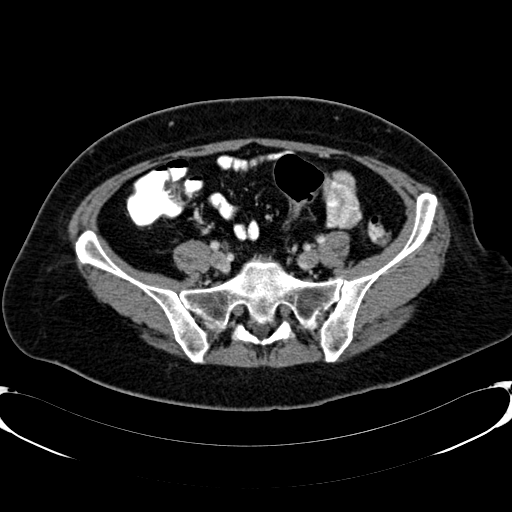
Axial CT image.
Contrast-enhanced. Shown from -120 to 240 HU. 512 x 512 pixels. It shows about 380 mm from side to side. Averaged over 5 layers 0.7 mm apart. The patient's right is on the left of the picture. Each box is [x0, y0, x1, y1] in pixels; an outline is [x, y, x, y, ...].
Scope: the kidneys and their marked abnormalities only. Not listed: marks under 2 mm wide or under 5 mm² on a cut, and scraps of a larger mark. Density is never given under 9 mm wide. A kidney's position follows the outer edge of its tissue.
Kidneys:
The slice lies below the level of the kidney, by about 5 cm; no kidney tissue is cut.